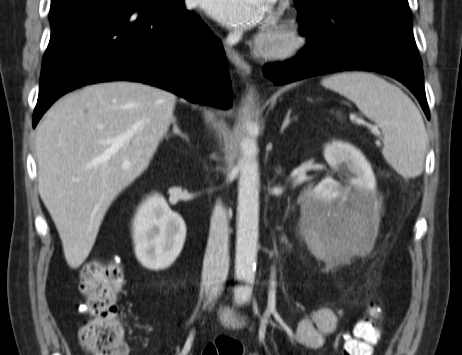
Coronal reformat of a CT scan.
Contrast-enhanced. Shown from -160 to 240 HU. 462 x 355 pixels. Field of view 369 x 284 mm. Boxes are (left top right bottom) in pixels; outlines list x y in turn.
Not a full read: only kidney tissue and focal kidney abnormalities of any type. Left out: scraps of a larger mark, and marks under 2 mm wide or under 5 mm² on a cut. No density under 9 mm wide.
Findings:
The right renal parenchyma is at (132 192 188 272). Left kidney tissue: outline (333 142 344 142 351 144 355 146 365 156 373 170 376 183 375 191 365 190 366 187 363 185 358 187 348 187 340 180 338 175 335 175 333 177 337 182 340 183 341 188 343 190 340 194 342 195 341 198 323 199 312 195 313 189 316 185 322 181 326 177 325 175 332 169 324 153 326 145).
75 mm focal abnormality of the left kidney, outline (345 184 348 184 350 187 364 185 366 188 362 188 362 189 377 191 379 196 378 234 372 248 368 251 366 255 352 256 349 259 348 263 339 264 331 270 326 271 327 266 311 253 299 235 299 229 302 222 303 194 306 190 311 190 312 194 319 198 336 199 345 197 346 196 344 195 340 195 344 191 352 191 342 190 341 188); attenuation near 45 HU, hypodense to the adjacent parenchyma (110 HU).